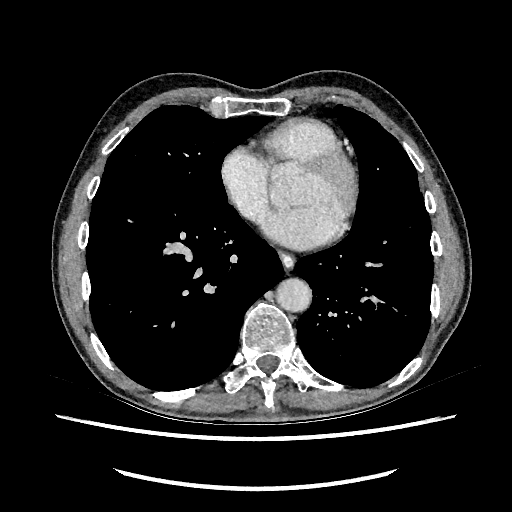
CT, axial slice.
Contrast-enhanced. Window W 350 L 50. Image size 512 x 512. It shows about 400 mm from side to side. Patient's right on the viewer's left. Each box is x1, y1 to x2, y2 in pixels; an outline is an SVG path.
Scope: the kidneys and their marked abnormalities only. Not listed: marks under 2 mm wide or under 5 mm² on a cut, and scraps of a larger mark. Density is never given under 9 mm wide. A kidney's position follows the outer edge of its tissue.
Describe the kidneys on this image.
No kidney is on this slice, which lies about 7 cm above the level of the kidneys.